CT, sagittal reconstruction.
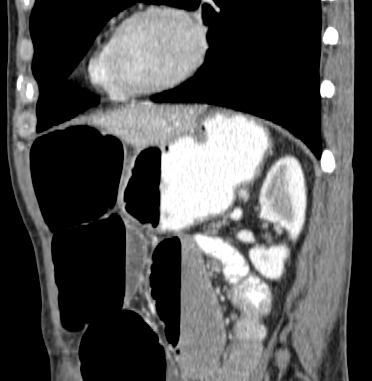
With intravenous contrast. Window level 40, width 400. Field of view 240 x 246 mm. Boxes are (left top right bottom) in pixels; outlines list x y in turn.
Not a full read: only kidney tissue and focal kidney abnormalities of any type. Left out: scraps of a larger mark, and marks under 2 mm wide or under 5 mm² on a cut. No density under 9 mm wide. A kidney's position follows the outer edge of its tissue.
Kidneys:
Left kidney tissue: in two parts, outline (275 246 289 246 290 254 287 257 286 262 282 268 282 273 275 278 267 278 263 274 259 273 250 253 253 248 262 248 267 251) and outline (287 155 292 156 300 163 300 168 304 172 305 220 302 226 302 230 299 236 297 237 290 236 288 229 278 223 272 223 268 220 264 220 262 213 261 190 264 185 265 179 268 175 268 172 281 158).
The left kidney shows no marked abnormality here.